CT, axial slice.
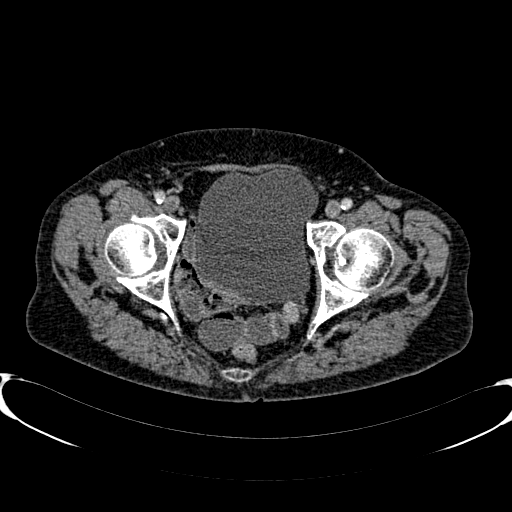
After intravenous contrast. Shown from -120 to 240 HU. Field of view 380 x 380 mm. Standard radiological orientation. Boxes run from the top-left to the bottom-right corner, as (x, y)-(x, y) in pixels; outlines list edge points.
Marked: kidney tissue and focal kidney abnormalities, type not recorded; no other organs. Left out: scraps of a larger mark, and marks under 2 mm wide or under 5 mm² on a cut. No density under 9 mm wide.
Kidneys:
No kidney is on this slice, which lies roughly 12 cm below the level of the kidney.